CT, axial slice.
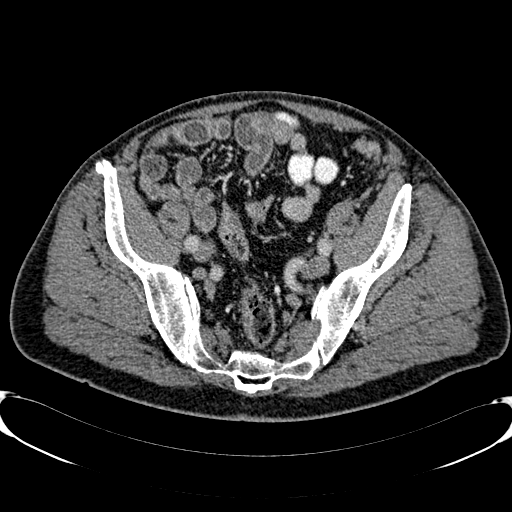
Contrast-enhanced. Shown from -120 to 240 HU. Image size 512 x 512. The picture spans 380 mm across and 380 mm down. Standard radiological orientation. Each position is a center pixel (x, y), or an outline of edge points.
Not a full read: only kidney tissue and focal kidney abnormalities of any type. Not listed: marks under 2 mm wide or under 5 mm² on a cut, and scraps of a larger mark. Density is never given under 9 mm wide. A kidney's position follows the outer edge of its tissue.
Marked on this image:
No kidney is on this slice, which lies about 9 cm below the level of the kidneys.